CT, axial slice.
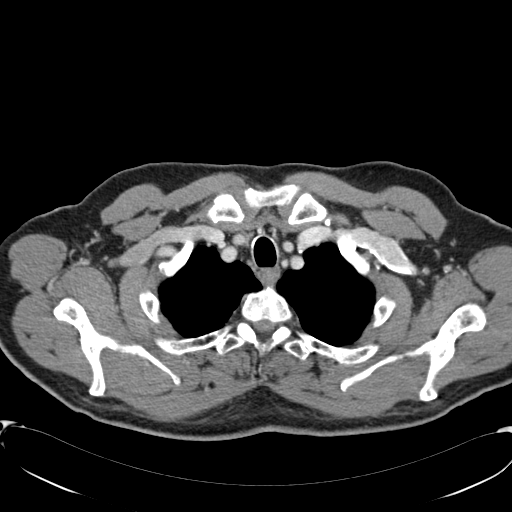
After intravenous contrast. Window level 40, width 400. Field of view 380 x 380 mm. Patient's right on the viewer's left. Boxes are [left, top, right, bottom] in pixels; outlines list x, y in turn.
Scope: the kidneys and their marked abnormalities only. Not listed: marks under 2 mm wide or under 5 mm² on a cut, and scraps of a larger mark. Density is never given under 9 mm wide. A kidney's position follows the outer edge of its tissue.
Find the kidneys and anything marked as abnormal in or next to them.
No kidney is on this slice, which lies roughly 24 cm above the level of the kidney.